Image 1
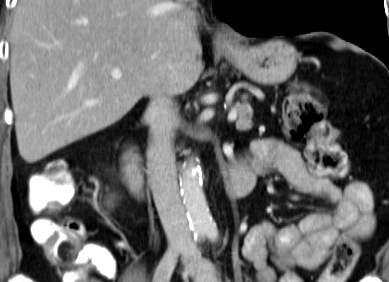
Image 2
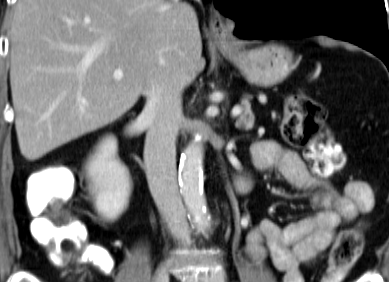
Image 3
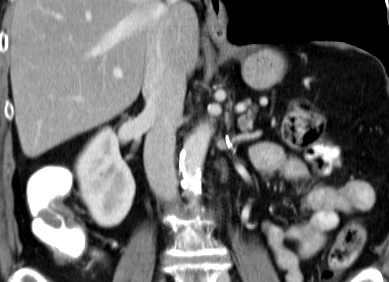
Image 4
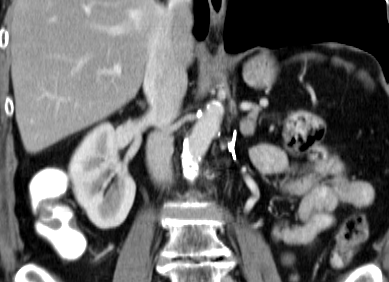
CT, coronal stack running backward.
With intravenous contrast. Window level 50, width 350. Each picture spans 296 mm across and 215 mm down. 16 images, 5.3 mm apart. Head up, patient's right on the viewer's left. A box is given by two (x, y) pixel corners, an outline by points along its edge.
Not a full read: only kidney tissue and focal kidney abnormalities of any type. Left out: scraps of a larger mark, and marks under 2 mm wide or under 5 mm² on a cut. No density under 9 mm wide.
Right kidney: first seen on image 2. On image 2, right kidney (84, 134)-(133, 223). Images 1 to 4: no lesion recorded.
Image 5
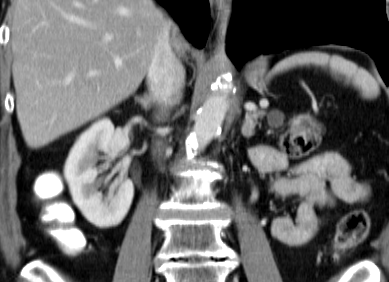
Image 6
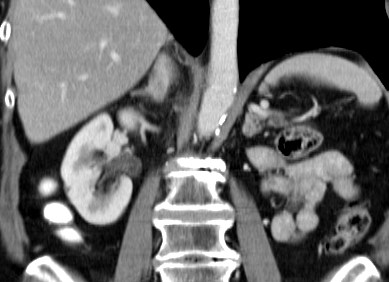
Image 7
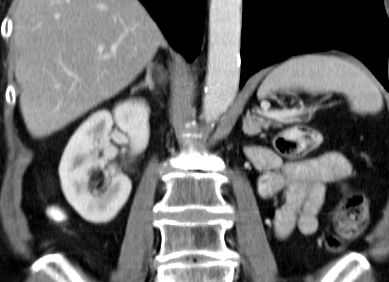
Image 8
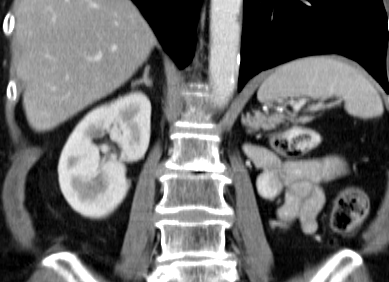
On image 7, right kidney (57, 99)-(151, 225). 6 x 4 mm lesion of the right kidney, lateral lower pole, seen on image 6, (63, 186)-(72, 194).
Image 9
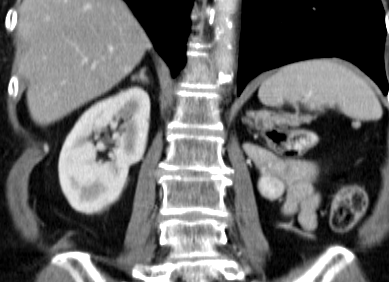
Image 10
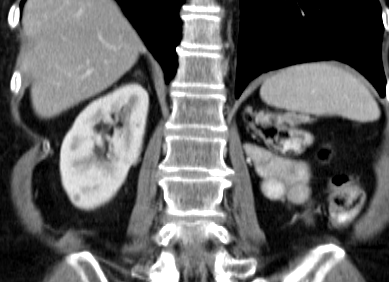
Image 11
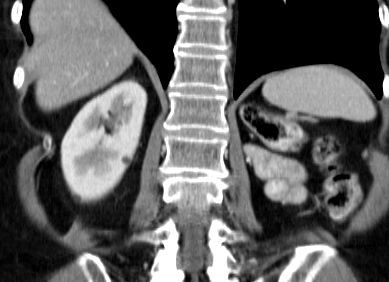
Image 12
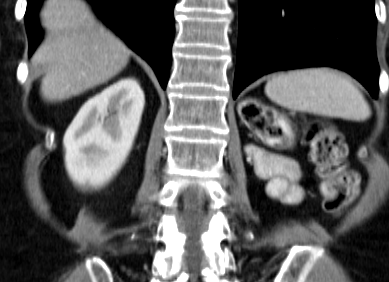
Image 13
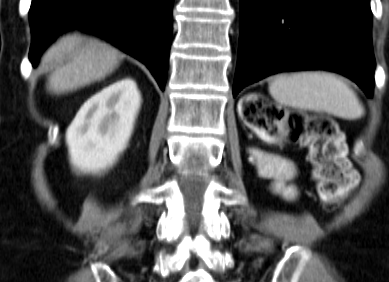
Image 10: right kidney (58, 82)-(150, 211). Lesion of the right kidney, posterolateral lower pole, 6 x 5 mm, on images 10 to 11, widest on image 11 at (72, 193)-(81, 204). The right kidney has a lesion of 7 x 7 mm, posteromedial interpolar region, seen on image 11, (120, 155)-(132, 166).
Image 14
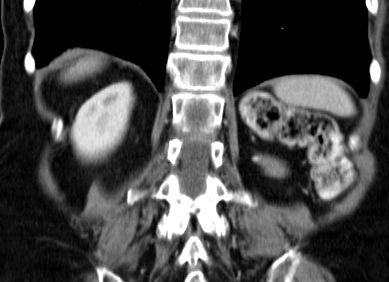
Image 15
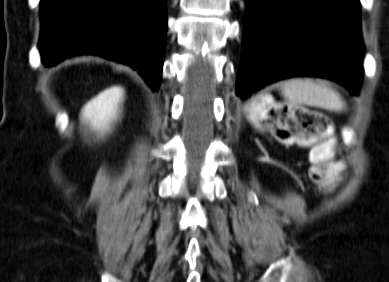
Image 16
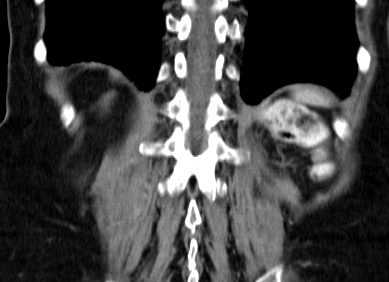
On image 14, right kidney (70, 81)-(134, 161). No lesion is marked on images 14 to 16. Right kidney: last seen on image 15.
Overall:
The right kidney measures about 12.5 cm from pole to pole (tissue volume about 210 mL), with three marked lesions seen on these images.
The left renal fossa holds no kidney.